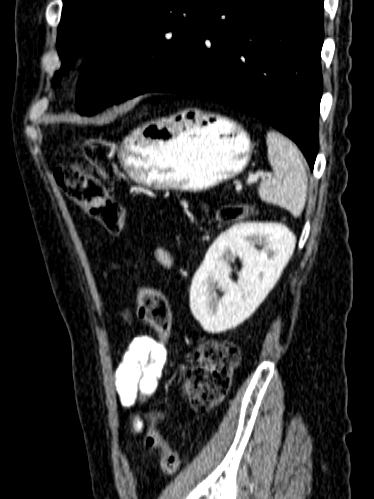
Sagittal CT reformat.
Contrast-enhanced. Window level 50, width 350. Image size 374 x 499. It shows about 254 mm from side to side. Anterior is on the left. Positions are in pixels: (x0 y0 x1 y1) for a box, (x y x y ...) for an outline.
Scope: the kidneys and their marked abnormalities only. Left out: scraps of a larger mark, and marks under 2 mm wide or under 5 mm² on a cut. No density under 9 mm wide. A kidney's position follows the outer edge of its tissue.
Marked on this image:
Left kidney tissue: (188 219 298 335).
The left kidney shows no marked focal abnormality here.